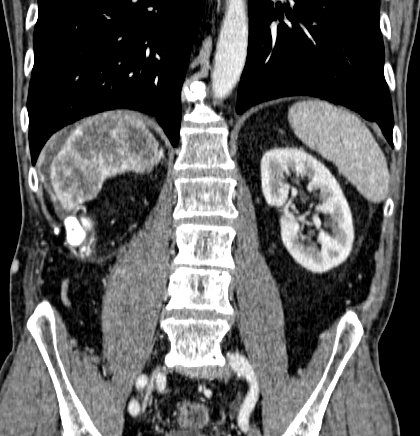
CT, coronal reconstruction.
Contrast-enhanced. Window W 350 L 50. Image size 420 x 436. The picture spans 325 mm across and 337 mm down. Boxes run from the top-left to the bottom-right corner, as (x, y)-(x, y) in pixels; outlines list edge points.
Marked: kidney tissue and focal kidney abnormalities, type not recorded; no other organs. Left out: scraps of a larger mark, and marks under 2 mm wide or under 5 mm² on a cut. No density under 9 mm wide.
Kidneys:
There is no right kidney. Left kidney tissue: outline (277, 147) (281, 147) (283, 149) (287, 147) (291, 149) (302, 149) (306, 153) (321, 161) (329, 169) (339, 184) (351, 210) (354, 231) (354, 239) (351, 252) (346, 260) (332, 270) (328, 270) (325, 273) (312, 273) (308, 270) (305, 270) (291, 256) (283, 244) (281, 237) (282, 215) (289, 215) (289, 218) (292, 221) (298, 223) (300, 227) (300, 237) (303, 239) (304, 243) (308, 246) (315, 246) (318, 250) (320, 249) (321, 245) (320, 240) (318, 238) (321, 231) (325, 231) (327, 233) (329, 233) (331, 231) (330, 217) (318, 209) (322, 201) (320, 198) (320, 194) (311, 184) (310, 181) (306, 177) (298, 177) (294, 173) (292, 173) (287, 178) (287, 183) (289, 185) (289, 195) (287, 197) (286, 204) (281, 208) (274, 208) (270, 206) (265, 199) (263, 190) (261, 188) (261, 158) (269, 149) (275, 149).
No focal abnormality is marked in the left kidney on this image.